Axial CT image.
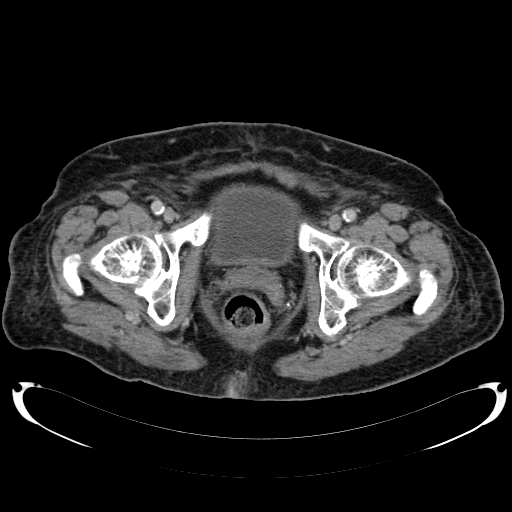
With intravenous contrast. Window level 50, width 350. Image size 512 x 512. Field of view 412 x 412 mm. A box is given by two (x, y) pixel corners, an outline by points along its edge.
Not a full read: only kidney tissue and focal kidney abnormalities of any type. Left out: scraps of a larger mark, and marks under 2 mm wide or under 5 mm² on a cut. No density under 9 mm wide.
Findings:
The slice lies below the level of the kidneys, by about 17 cm; no kidney tissue is cut.